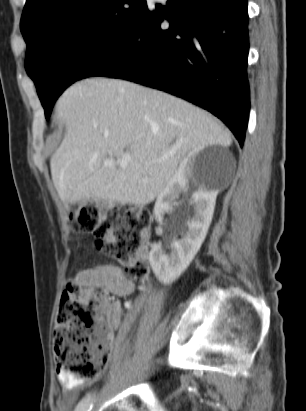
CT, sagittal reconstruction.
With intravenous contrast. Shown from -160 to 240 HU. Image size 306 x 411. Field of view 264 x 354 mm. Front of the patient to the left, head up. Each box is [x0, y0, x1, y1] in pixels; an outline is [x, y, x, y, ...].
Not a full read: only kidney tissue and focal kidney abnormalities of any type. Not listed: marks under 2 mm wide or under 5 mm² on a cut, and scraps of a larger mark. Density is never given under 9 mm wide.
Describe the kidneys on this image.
Right kidney tissue: outline [202, 146, 205, 147, 195, 156, 191, 166, 192, 179, 195, 183, 202, 185, 204, 188, 221, 191, 217, 197, 217, 202, 214, 208, 212, 222, 208, 234, 204, 240, 203, 245, 198, 251, 195, 259, 182, 275, 172, 284, 162, 284, 155, 277, 149, 264, 149, 253, 153, 245, 159, 243, 161, 245, 163, 253, 167, 255, 171, 250, 172, 244, 183, 237, 184, 232, 188, 228, 188, 222, 193, 212, 190, 204, 190, 198, 196, 189, 192, 187, 188, 188, 180, 196, 180, 203, 177, 206, 173, 206, 162, 217, 161, 220, 157, 220, 153, 216, 154, 204, 161, 189, 180, 165, 184, 157, 191, 149].
| Finding | Site and notes | Size | Density | Location |
|---|---|---|---|---|
| focal abnormality, right kidney | posterior upper pole | 42 by 39 mm | about 5 HU inside, close to water in density | outline [208, 145, 223, 145, 232, 152, 232, 155, 237, 163, 232, 183, 224, 190, 209, 190, 203, 188, 201, 185, 197, 185, 192, 180, 191, 165, 194, 157, 199, 151] |